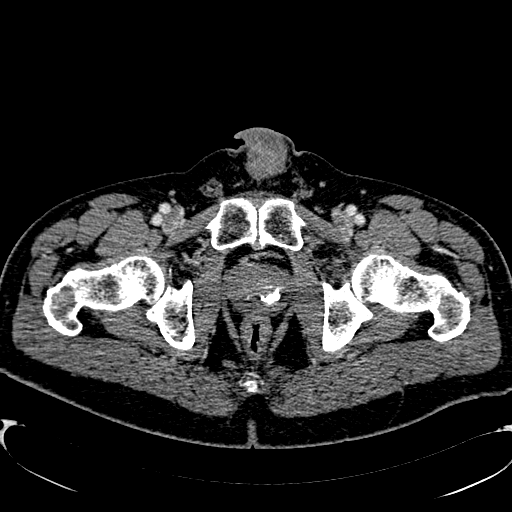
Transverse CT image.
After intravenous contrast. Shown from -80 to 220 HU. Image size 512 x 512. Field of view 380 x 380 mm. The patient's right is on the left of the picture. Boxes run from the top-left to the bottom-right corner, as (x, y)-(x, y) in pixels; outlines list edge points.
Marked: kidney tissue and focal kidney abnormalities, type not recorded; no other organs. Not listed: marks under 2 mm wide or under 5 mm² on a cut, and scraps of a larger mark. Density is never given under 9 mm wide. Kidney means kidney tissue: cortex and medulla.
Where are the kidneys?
The slice lies below the level of the kidney, by about 20 cm; no kidney tissue is cut.
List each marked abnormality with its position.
None.